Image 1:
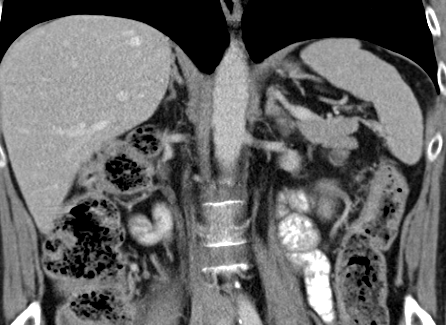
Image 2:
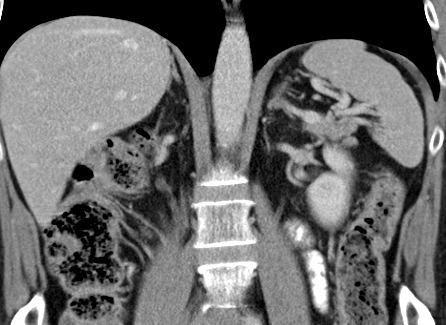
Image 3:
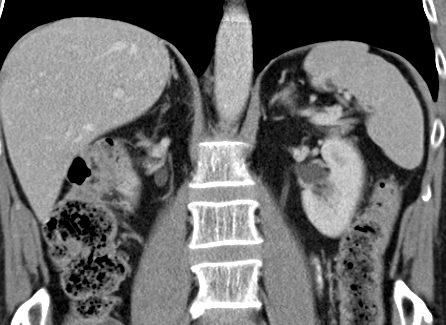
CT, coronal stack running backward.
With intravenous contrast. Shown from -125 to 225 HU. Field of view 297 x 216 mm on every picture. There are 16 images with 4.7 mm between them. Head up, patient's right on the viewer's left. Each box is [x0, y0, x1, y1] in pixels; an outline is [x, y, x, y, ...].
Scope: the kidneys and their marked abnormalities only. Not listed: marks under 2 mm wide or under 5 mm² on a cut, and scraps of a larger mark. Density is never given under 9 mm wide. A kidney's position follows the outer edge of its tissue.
The left kidney comes into view on image 1. Right kidney: first seen on image 3. On image 2, left kidney [305, 146, 354, 231]. Images 1 to 3: no focal abnormality recorded.
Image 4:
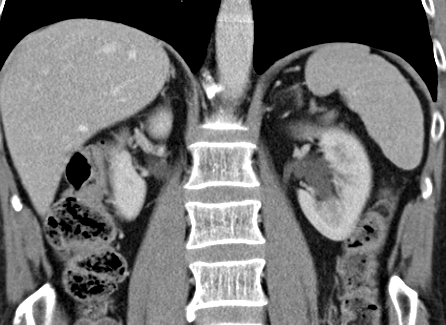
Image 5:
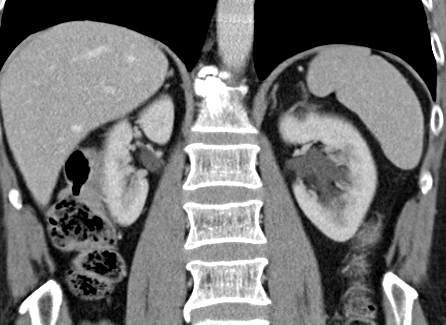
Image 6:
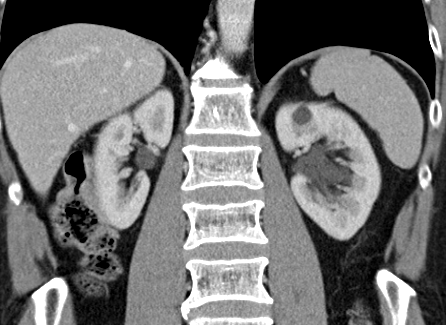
Image 5: left kidney [278, 109, 379, 244]. A focal abnormality on the left continues beyond image 6.
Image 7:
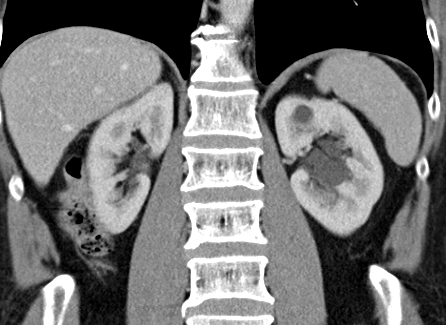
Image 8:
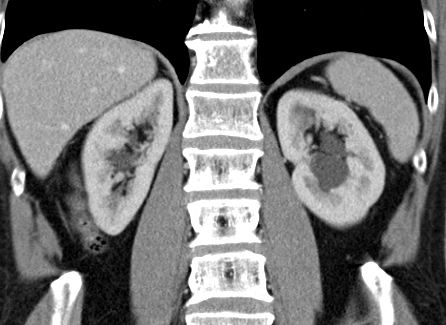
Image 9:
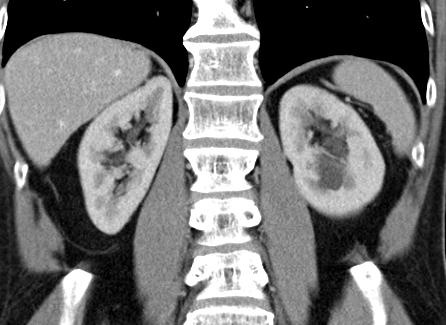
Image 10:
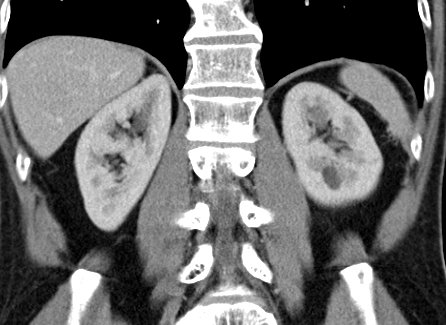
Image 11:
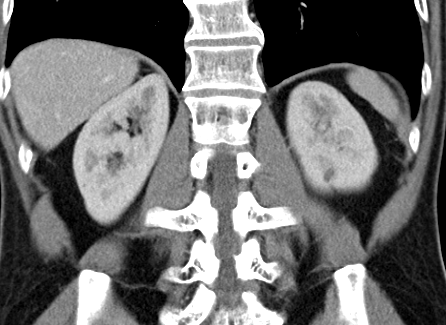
On image 8, right kidney [81, 78, 175, 238] and left kidney [275, 88, 388, 228]. 13 by 12 mm focal abnormality of the left kidney, anteromedial upper pole, seen from image 5 to 8; on image 6 it is at [292, 105, 313, 125]; attenuation near 5 HU, near water density. Left renal focal abnormality, at the junction of the lower pole and mid portion, seen from image 7 to 10; on image 8 it is at point (330, 181); marked on only a few slices.
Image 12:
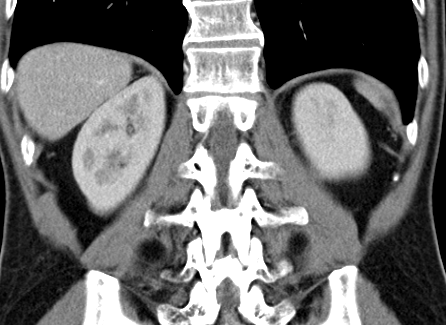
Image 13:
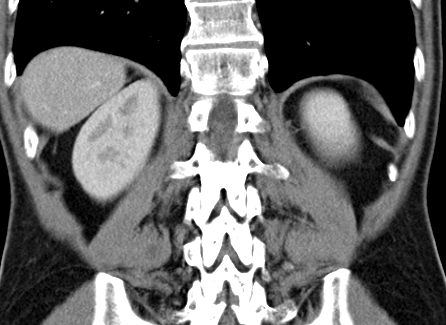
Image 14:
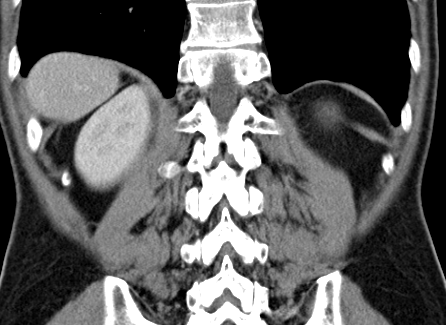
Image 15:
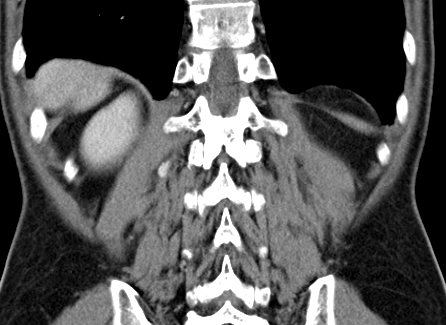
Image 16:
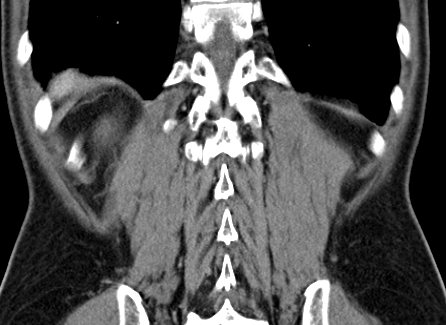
On image 12, right kidney [70, 75, 166, 217] and left kidney [291, 81, 372, 178]. No focal abnormality is marked on images 12 to 16. The left kidney ends on image 13. The right kidney ends on image 15.
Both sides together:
The right kidney measures about 11 cm from pole to pole (tissue volume about 150 mL), with no marked focal abnormalities.
Left kidney: about 11.5 cm long, about 160 mL of kidney tissue, two marked focal abnormalities.